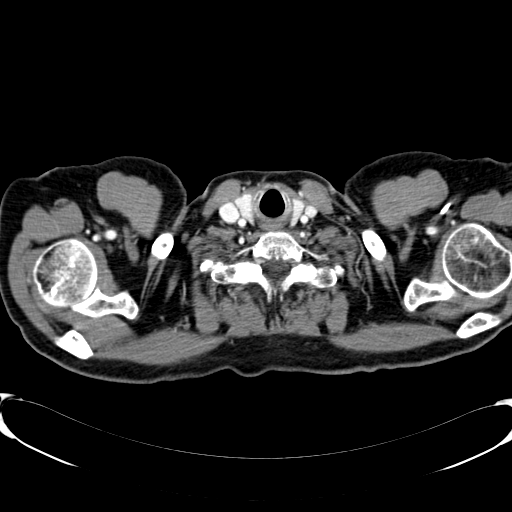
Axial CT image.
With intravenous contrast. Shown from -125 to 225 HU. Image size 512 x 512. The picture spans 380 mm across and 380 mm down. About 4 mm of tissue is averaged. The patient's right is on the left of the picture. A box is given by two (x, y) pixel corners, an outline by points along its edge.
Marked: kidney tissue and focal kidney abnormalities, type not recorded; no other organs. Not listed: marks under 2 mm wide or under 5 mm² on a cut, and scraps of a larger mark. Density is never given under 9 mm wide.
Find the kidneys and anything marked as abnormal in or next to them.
This slice is about 31 cm above the level of the kidneys and shows no kidney.